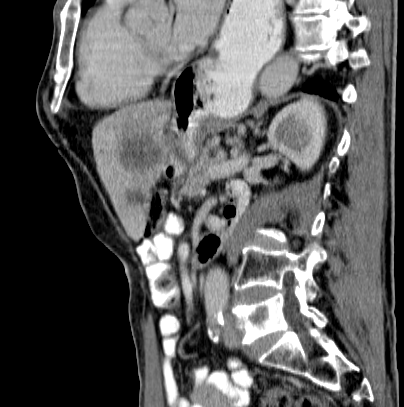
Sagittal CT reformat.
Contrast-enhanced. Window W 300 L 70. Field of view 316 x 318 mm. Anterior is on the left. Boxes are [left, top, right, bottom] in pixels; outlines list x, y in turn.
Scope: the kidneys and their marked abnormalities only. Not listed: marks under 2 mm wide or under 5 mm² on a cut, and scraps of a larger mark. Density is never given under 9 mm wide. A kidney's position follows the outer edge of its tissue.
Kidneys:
Left kidney tissue: outline [304, 99, 314, 100, 322, 105, 325, 110, 326, 117, 326, 135, 319, 159, 309, 171, 303, 172, 294, 164, 285, 159, 277, 150, 273, 149, 272, 145, 269, 143, 267, 134, 272, 124, 272, 121, 282, 109, 286, 106].
No focal abnormality is marked in the left kidney on this image.